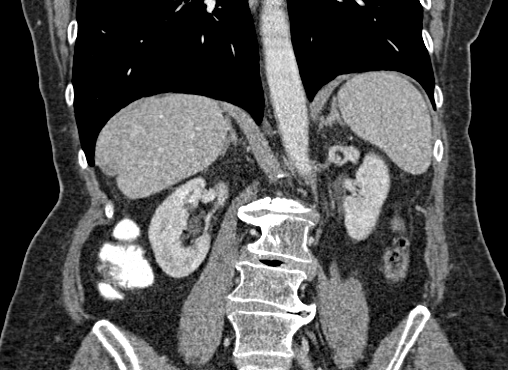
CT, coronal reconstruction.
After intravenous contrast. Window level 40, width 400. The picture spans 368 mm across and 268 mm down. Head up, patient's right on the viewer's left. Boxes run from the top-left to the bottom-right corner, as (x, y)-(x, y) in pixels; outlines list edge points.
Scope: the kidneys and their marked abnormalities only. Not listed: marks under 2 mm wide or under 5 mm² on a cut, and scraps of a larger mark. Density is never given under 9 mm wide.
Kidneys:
Right kidney tissue: in two parts, outline (195, 178) (203, 178) (206, 181) (205, 189) (203, 191) (204, 196) (195, 207) (190, 209) (190, 217) (187, 221) (188, 226) (184, 230) (184, 235) (182, 237) (181, 243) (183, 245) (193, 245) (196, 240) (205, 233) (208, 233) (210, 238) (209, 252) (197, 270) (184, 278) (171, 278) (164, 273) (155, 262) (148, 235) (148, 228) (150, 220) (159, 206) (183, 183) and outline (217, 183) (225, 184) (224, 187) (227, 190) (225, 200) (222, 206) (220, 207) (216, 206) (216, 198) (215, 197) (215, 190) (219, 188) (215, 186). Left kidney tissue: outline (372, 153) (378, 155) (384, 162) (392, 187) (385, 200) (385, 203) (381, 208) (380, 215) (376, 222) (376, 227) (365, 239) (357, 241) (352, 238) (347, 231) (345, 225) (346, 213) (344, 211) (344, 201) (349, 196) (358, 193) (356, 173) (366, 156).
No focal abnormality is marked in either kidney on this image.